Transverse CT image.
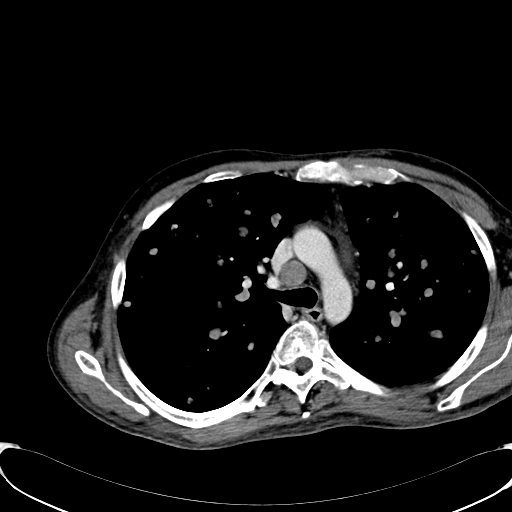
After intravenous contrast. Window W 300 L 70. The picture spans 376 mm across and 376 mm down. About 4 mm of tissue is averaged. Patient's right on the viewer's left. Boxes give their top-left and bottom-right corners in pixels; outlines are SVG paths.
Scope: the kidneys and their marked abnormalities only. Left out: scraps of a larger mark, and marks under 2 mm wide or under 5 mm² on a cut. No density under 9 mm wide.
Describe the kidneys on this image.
This slice is roughly 18 cm above the level of the kidneys and shows no kidney.